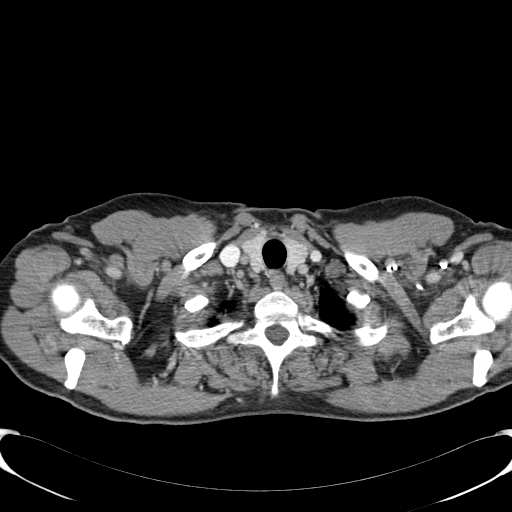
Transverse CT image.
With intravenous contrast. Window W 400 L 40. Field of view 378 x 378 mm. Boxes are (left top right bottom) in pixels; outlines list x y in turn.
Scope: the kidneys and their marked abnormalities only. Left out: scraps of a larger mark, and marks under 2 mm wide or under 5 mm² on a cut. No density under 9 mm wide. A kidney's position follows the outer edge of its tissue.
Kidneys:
The slice lies above the level of the kidney, by roughly 29 cm; no kidney tissue is cut.